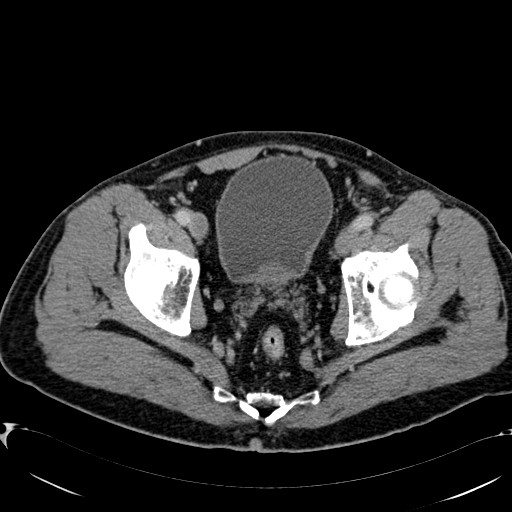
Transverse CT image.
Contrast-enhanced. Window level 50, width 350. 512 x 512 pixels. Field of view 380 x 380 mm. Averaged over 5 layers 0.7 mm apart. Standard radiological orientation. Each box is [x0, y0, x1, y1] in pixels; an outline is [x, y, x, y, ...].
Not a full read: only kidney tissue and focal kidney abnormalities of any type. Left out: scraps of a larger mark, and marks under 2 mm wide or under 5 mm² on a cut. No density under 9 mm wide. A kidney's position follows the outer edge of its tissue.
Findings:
This slice is about 16 cm below the level of the kidney and shows no kidney.